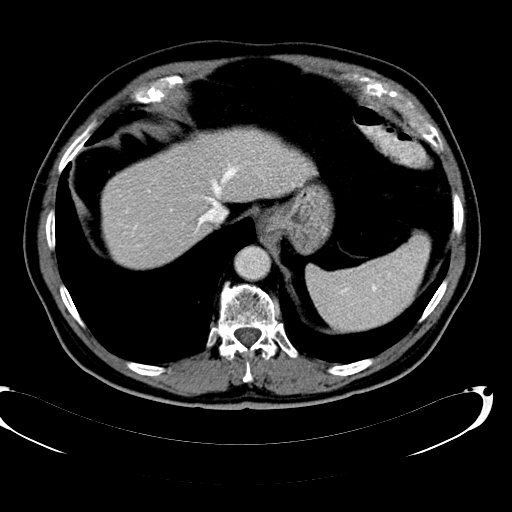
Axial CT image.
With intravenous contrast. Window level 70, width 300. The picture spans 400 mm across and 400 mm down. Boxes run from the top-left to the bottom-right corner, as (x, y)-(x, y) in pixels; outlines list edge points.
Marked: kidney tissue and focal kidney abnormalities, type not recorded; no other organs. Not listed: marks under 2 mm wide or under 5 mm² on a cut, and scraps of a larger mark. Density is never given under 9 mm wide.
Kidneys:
This slice is roughly 5 cm above the level of the kidney and shows no kidney.